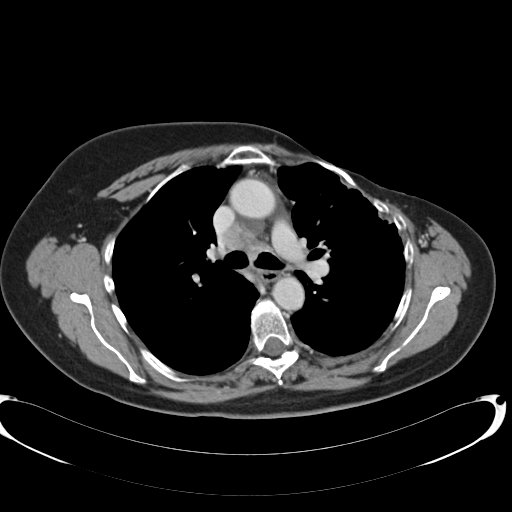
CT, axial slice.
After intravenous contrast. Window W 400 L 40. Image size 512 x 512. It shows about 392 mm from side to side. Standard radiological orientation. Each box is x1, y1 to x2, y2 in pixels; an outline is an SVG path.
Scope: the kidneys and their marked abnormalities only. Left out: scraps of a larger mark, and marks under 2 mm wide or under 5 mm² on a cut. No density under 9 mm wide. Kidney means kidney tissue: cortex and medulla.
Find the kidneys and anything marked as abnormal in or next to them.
No kidney is on this slice, which lies about 18 cm above the level of the kidneys.